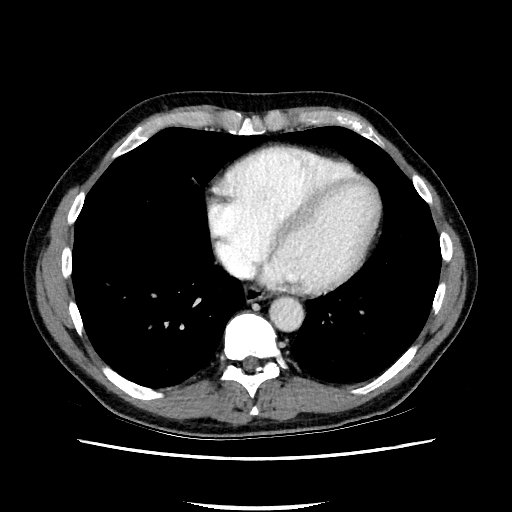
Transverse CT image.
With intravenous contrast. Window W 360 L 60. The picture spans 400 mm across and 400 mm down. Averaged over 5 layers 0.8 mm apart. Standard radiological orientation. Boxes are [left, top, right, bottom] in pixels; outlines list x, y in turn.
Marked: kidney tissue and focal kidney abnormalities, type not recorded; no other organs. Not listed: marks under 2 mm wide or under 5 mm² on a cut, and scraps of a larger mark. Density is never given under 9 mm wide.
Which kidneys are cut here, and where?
The slice lies above the level of the kidneys, by roughly 8 cm; no kidney tissue is cut.
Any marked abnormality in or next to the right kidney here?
No.
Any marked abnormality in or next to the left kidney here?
No.